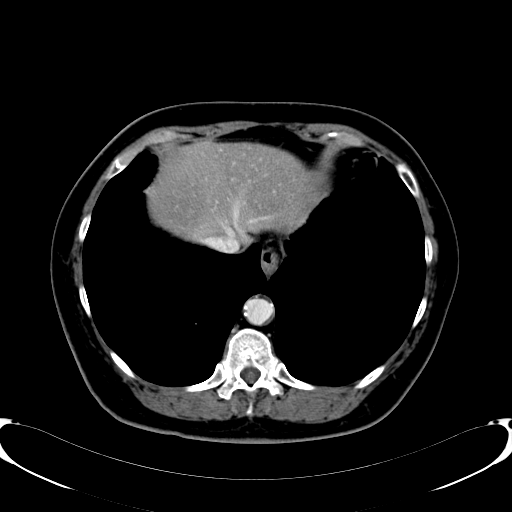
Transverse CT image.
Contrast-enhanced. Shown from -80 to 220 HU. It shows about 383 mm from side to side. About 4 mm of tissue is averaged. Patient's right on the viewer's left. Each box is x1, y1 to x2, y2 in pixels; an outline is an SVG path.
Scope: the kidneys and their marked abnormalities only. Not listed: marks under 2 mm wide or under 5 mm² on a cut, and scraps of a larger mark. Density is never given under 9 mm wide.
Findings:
This slice is about 5 cm above the level of the kidneys and shows no kidney.